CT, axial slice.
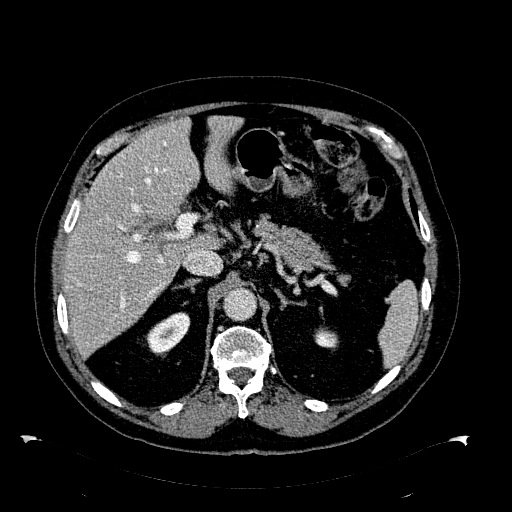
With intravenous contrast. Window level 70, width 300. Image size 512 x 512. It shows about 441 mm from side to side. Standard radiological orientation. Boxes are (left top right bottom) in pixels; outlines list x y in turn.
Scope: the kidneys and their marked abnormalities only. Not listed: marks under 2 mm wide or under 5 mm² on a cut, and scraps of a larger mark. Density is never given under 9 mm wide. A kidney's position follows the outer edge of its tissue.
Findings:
Right kidney tissue: (144 310 191 355), cut through its upper third. The left renal parenchyma is at (311 325 341 350), cut through its upper third.
No focal abnormality is recorded in either kidney on this cut.